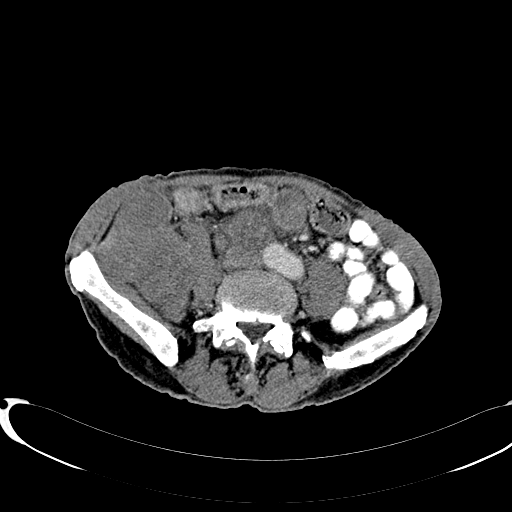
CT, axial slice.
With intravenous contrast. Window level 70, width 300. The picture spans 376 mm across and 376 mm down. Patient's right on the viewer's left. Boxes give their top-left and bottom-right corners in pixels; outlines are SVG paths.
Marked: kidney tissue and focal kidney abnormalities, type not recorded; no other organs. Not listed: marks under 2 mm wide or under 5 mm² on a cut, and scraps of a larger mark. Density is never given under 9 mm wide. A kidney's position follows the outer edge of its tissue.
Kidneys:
This slice is roughly 5 cm below the level of the kidneys and shows no kidney.